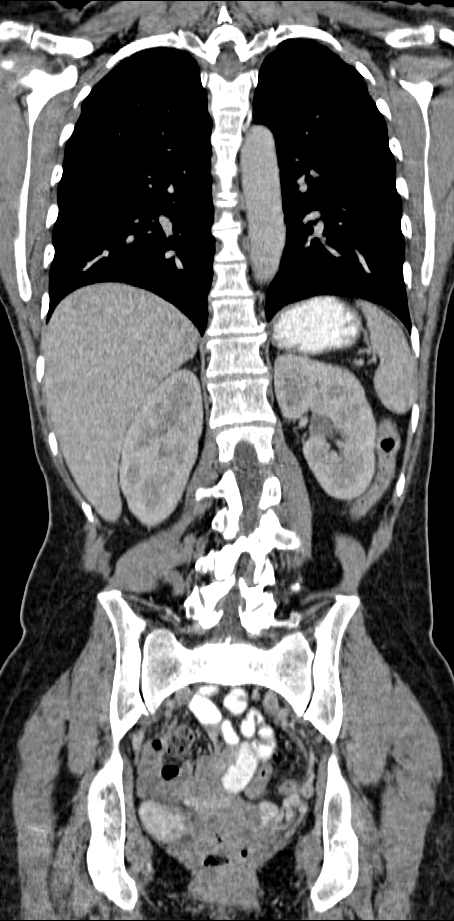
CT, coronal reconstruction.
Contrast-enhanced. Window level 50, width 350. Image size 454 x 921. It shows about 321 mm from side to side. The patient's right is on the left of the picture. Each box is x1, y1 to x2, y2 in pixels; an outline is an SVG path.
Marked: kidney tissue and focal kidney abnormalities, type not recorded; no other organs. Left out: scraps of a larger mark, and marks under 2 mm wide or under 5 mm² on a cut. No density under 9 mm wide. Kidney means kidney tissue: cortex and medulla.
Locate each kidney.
Right kidney tissue: x1=118 y1=367 x2=205 y2=528. The left renal parenchyma is at x1=272 y1=354 x2=377 y2=503.
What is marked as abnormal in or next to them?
No focal abnormality is marked in either kidney on this image.